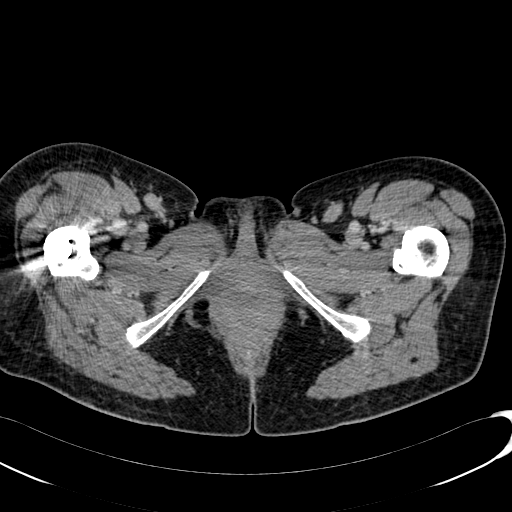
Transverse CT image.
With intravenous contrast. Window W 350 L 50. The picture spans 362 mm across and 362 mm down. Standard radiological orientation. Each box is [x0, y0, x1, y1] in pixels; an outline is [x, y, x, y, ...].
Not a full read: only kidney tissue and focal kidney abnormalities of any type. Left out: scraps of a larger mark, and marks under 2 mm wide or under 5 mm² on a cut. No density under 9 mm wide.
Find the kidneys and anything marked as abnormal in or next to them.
The slice lies below the level of the kidneys, by roughly 25 cm; no kidney tissue is cut.